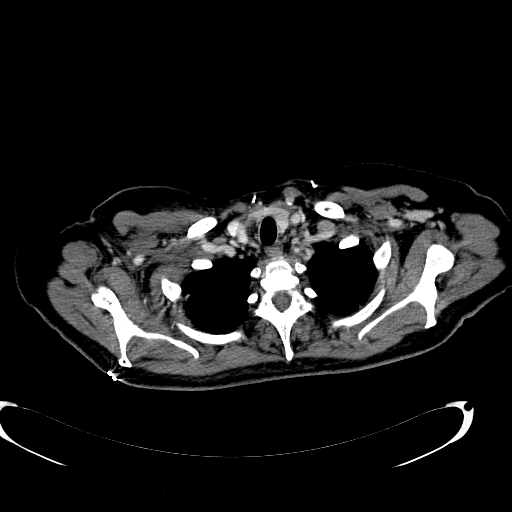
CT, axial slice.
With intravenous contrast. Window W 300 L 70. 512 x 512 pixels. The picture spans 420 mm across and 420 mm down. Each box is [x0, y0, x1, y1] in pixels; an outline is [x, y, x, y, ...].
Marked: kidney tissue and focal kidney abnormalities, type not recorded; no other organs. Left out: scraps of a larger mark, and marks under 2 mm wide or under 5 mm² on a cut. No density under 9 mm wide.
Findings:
The slice lies above the level of the kidneys, by about 24 cm; no kidney tissue is cut.